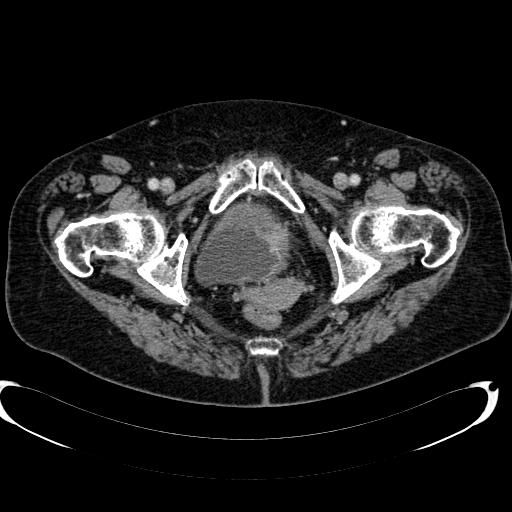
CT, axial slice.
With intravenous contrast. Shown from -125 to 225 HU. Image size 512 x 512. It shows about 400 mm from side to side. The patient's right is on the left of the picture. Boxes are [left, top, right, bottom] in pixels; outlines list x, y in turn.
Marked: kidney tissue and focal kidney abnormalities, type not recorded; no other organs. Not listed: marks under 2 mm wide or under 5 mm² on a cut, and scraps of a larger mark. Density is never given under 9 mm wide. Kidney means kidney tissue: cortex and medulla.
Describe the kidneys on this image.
The slice lies below the level of the kidneys, by about 15 cm; no kidney tissue is cut.